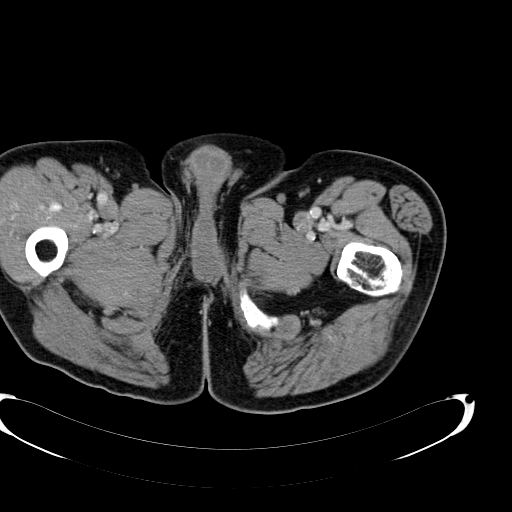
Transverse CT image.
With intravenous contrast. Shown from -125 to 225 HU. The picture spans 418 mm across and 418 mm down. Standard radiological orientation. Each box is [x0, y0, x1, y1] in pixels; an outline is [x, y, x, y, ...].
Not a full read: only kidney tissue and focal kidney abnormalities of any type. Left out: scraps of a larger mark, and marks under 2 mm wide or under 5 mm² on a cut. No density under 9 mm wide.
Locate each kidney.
The slice lies below the level of the kidneys, by roughly 22 cm; no kidney tissue is cut.
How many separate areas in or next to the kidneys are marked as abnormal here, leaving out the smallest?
None.